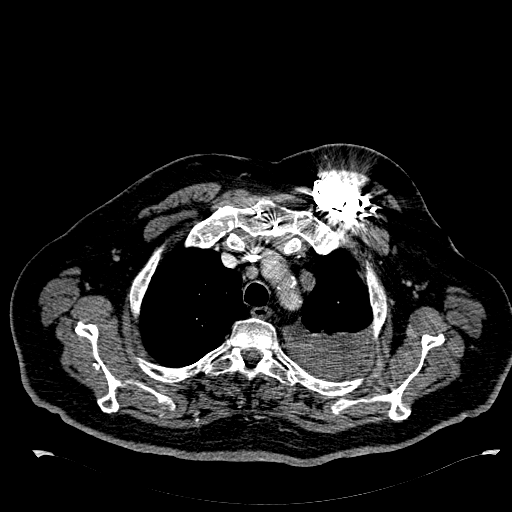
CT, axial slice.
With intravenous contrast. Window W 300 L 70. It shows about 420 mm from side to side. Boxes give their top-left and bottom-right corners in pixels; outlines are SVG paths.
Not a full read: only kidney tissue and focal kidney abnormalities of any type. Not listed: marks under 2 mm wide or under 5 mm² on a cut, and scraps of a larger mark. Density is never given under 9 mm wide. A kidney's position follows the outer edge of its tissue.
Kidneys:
The slice lies above the level of the kidneys, by about 22 cm; no kidney tissue is cut.